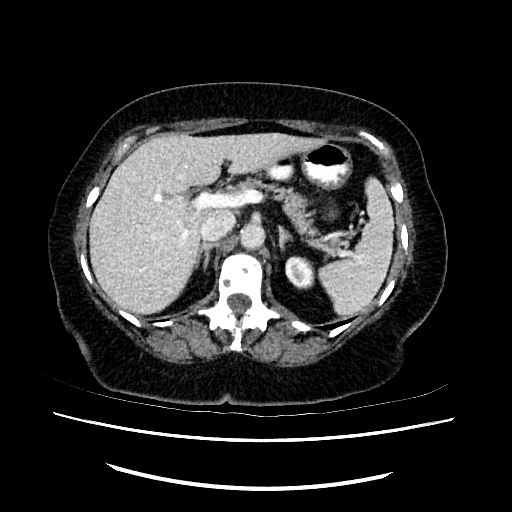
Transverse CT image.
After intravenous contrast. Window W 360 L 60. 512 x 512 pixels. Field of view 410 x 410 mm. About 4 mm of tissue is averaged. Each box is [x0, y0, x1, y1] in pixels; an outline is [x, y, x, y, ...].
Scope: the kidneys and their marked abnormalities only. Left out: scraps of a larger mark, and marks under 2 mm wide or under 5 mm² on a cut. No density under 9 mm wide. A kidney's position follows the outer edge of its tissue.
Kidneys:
The right kidney is not seen on this cut. The left renal parenchyma is at [284, 255, 316, 290]; the slice crosses its upper pole.
No focal abnormality is recorded in the left kidney on this cut.